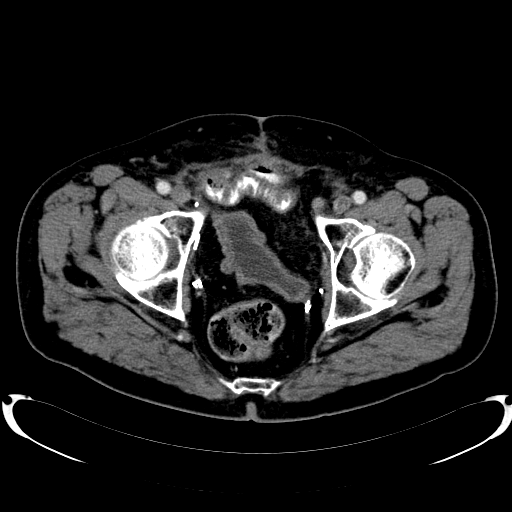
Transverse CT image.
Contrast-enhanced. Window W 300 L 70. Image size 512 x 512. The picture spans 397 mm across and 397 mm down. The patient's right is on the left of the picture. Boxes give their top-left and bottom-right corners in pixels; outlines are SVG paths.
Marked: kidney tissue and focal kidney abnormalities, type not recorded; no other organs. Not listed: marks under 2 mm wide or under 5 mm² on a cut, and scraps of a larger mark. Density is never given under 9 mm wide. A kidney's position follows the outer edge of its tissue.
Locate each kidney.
This slice is roughly 15 cm below the level of the kidneys and shows no kidney.
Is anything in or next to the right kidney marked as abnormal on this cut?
No.
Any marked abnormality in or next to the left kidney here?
No.